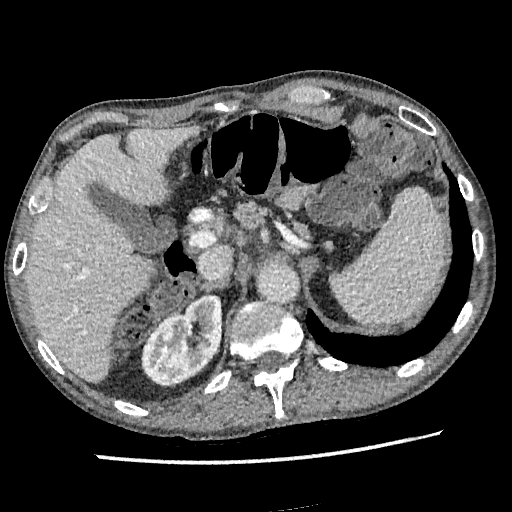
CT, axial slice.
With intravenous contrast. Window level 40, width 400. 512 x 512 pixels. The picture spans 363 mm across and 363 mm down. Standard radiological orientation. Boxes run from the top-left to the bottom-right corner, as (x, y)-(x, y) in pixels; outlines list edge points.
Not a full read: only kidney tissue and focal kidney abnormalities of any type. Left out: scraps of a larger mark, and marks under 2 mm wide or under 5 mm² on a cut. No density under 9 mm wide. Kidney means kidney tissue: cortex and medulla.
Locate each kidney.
Right kidney tissue: outline (210, 295) (215, 295) (217, 298) (219, 298) (221, 305) (220, 344) (212, 360) (205, 368) (197, 372) (193, 377) (184, 379) (182, 382) (179, 382) (175, 385) (158, 385) (145, 374) (144, 369) (142, 368) (142, 353) (144, 352) (145, 344) (150, 338) (152, 331) (156, 329) (159, 324) (168, 317) (175, 315) (184, 315) (187, 311) (187, 307) (191, 305) (193, 302) (195, 302) (203, 296). No left kidney on this image.
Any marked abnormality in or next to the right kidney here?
No. No focal lesion is recorded in the right kidney on this cut.
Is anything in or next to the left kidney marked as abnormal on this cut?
No.